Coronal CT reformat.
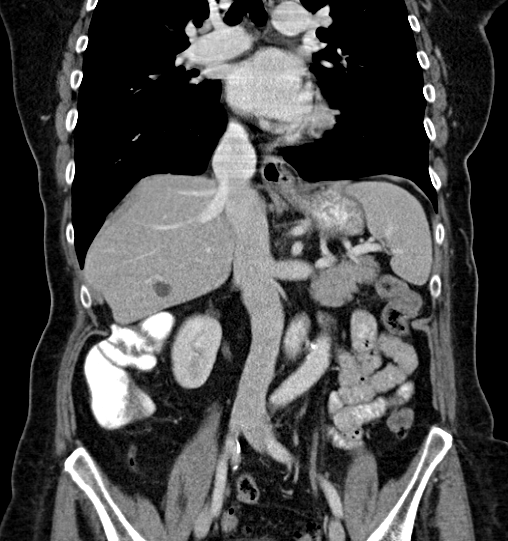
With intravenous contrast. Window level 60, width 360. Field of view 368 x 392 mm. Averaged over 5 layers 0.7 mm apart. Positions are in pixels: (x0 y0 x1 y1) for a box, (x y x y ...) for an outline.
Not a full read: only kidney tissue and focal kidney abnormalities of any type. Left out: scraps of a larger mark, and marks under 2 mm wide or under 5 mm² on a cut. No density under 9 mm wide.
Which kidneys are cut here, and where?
Right kidney tissue: (170 312 225 391). The left kidney is not seen on this cut.
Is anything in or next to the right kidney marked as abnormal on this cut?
No. No focal lesion is recorded in the right kidney on this cut.
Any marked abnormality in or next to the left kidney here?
No.